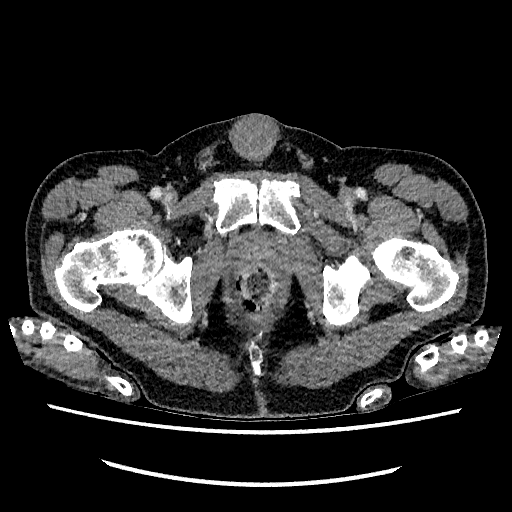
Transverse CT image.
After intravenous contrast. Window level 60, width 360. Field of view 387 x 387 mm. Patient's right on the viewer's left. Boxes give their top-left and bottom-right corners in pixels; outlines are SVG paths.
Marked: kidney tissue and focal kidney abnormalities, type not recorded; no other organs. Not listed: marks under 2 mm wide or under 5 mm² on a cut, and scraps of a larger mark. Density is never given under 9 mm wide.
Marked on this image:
This slice is roughly 21 cm below the level of the kidney and shows no kidney.